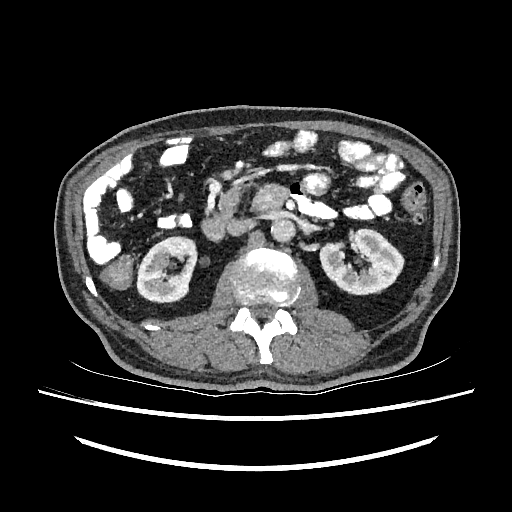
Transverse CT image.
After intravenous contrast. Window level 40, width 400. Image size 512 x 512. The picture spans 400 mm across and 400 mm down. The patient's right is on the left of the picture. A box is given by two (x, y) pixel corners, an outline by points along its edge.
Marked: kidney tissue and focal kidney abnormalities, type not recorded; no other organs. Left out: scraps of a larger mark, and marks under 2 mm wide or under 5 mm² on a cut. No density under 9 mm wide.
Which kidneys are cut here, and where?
Right kidney tissue: outline (169, 238) (188, 238) (193, 242) (194, 247) (195, 243) (197, 262) (188, 280) (190, 286) (188, 288) (188, 292) (184, 297) (181, 297) (177, 301) (172, 302) (152, 302) (147, 296) (142, 294) (141, 290) (140, 292) (138, 291) (139, 268) (149, 251) (152, 248) (165, 242) (165, 240). Left kidney tissue: outline (359, 229) (370, 229) (382, 234) (404, 256) (405, 265) (402, 269) (399, 278) (397, 276) (397, 277) (397, 281) (386, 290) (369, 295) (348, 295) (348, 293) (336, 286) (333, 280) (331, 282) (324, 273) (320, 261) (320, 251) (324, 246) (330, 243) (337, 243) (341, 246) (341, 258) (347, 268) (354, 270) (356, 272) (368, 272) (372, 266) (371, 264) (365, 261) (365, 259) (356, 248) (356, 244) (354, 243) (354, 234).
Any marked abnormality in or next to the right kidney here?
No. No focal abnormality is marked in the right kidney on this image.
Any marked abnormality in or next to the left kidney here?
No. The left kidney shows no marked abnormality here.